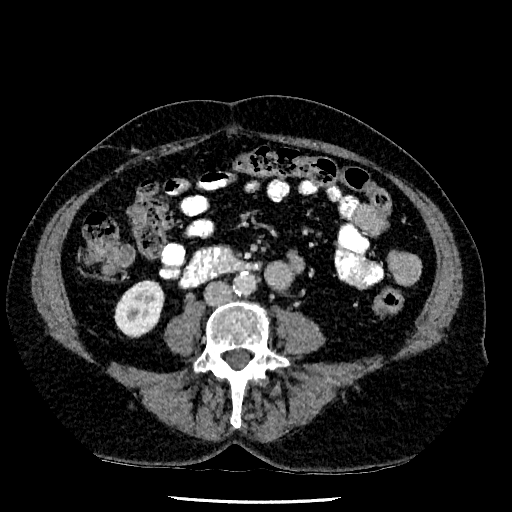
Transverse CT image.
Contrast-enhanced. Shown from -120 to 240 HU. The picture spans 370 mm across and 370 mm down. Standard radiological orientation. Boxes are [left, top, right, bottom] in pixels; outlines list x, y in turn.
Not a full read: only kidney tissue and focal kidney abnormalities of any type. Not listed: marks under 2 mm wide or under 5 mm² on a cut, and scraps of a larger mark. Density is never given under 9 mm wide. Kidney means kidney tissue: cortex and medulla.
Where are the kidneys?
Right kidney tissue: [113, 279, 164, 337]; the slice crosses its lower pole. No left kidney on this image.
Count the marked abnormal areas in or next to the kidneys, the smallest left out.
None.
The right kidney shows no marked focal lesion here.